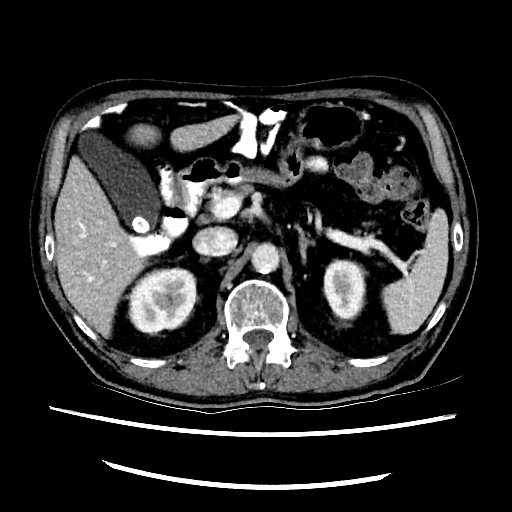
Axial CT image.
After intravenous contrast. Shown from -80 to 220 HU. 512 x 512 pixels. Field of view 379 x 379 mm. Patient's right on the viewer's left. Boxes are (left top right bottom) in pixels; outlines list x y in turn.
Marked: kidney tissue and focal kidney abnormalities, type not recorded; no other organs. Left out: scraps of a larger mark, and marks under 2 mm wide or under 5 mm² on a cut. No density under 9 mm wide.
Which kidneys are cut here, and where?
Right kidney tissue: outline (163 269 182 269 192 274 196 281 196 304 190 315 186 318 185 322 180 326 173 328 172 330 169 330 168 328 164 328 161 331 152 332 150 334 149 332 139 331 132 323 130 317 130 301 132 288 140 278 146 276 147 274 156 272 157 270), cut through its upper pole. Left kidney tissue: outline (335 261 355 262 361 265 366 270 365 299 363 300 361 311 353 319 344 320 336 316 335 313 332 311 330 305 328 304 326 293 324 292 324 276 326 275 327 267 332 262); the slice crosses its upper pole.
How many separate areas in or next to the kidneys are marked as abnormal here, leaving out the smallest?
None.
No focal abnormality is marked in either kidney on this image.